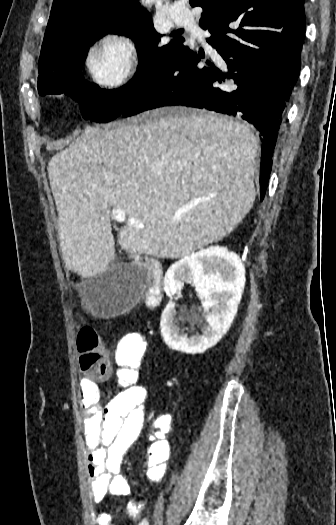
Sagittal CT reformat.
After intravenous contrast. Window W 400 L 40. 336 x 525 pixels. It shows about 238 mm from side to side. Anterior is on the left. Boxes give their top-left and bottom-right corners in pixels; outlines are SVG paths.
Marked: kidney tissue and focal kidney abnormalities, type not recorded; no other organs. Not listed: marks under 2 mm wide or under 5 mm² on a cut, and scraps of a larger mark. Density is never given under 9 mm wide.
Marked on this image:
The right renal parenchyma is at x1=158 y1=244 x2=248 y2=356.
Focal abnormality of the right kidney, at x1=214 y1=258 x2=228 y2=269; only its edge is cut here.